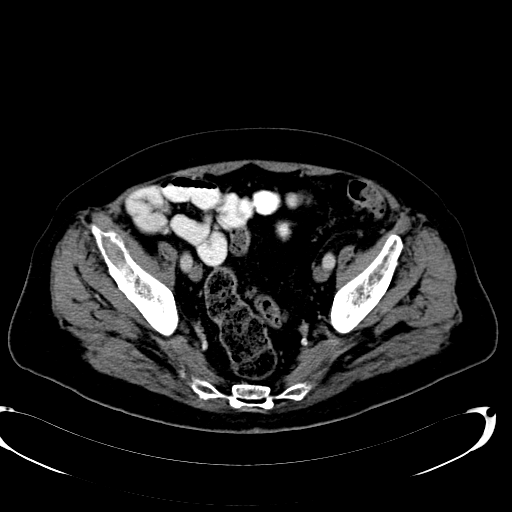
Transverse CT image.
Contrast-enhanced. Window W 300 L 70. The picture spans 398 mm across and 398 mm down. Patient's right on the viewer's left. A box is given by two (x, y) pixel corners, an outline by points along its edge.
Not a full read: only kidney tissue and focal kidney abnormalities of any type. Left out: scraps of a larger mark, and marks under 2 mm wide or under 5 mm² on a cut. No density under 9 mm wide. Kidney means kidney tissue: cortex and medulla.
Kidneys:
This slice is about 13 cm below the level of the kidneys and shows no kidney.